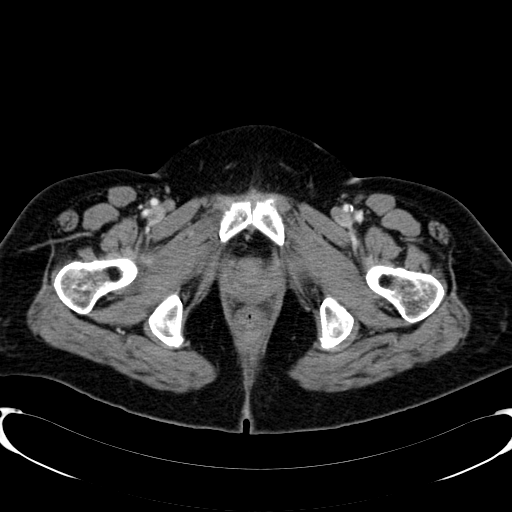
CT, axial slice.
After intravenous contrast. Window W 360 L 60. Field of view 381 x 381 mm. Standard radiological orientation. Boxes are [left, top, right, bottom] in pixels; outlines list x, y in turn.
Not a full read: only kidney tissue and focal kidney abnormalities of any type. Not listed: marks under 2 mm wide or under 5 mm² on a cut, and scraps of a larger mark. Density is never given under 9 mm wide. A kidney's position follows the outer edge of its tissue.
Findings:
This slice is roughly 19 cm below the level of the kidneys and shows no kidney.